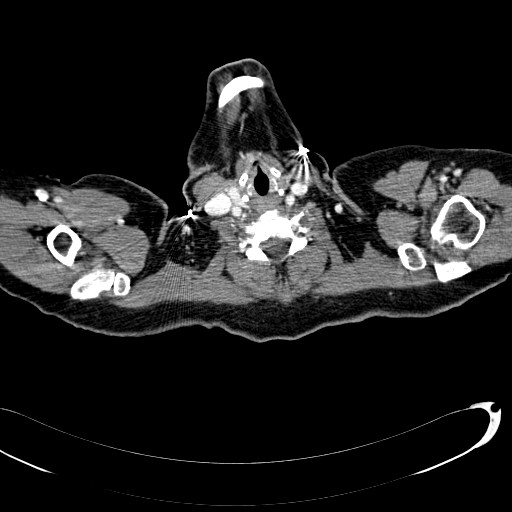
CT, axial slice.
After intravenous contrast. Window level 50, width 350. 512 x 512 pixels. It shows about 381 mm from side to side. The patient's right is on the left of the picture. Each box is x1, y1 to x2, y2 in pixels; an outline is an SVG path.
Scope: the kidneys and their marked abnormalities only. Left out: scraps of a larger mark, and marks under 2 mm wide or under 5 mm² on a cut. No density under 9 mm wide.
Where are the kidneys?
No kidney is on this slice, which lies roughly 30 cm above the level of the kidneys.
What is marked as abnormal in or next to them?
None.